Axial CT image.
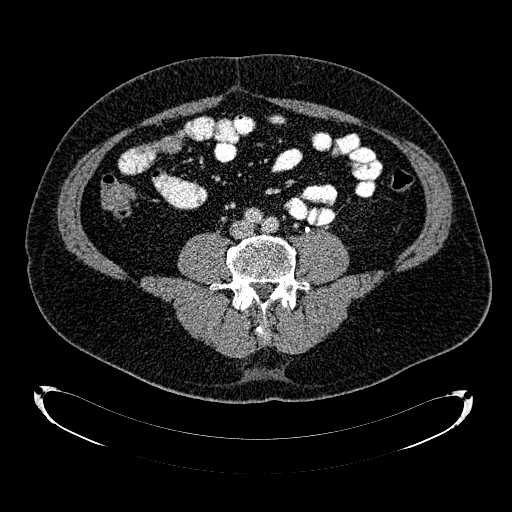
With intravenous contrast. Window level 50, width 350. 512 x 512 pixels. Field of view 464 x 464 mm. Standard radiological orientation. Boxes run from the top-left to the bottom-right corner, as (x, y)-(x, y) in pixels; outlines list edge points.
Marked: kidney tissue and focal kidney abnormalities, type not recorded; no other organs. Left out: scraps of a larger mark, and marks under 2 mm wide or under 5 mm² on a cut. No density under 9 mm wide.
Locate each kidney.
The slice lies below the level of the kidneys, by less than 3 cm; no kidney tissue is cut.
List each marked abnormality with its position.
None.